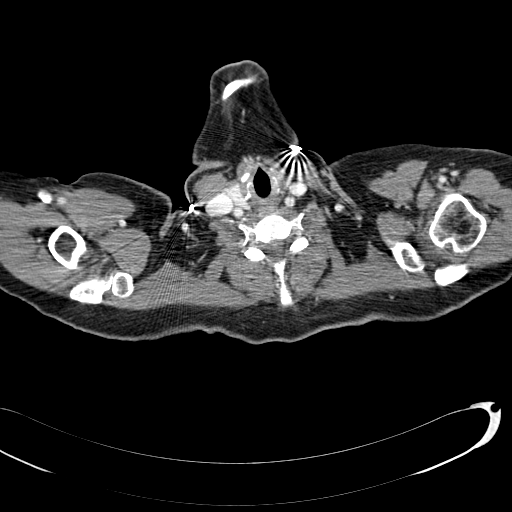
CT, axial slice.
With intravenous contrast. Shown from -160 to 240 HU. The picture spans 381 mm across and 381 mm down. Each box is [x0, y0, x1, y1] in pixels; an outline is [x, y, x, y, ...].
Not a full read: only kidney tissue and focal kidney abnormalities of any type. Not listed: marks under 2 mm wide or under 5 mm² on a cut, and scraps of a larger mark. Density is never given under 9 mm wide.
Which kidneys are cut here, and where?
This slice is roughly 29 cm above the level of the kidneys and shows no kidney.
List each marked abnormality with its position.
None.